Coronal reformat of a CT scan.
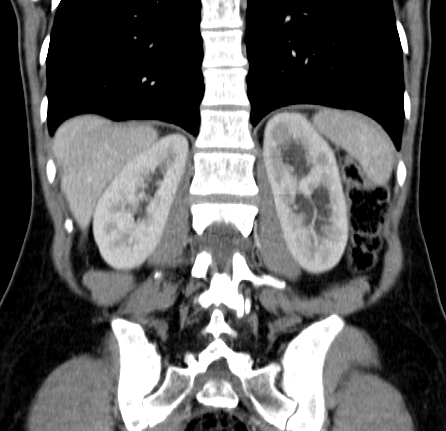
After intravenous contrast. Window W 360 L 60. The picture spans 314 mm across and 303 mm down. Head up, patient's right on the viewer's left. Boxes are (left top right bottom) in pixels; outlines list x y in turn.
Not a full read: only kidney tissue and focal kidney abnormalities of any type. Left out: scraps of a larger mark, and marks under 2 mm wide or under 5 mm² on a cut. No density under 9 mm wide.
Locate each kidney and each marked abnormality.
Right kidney tissue: (91 130 190 271). Left kidney tissue: (261 109 350 275).
No focal abnormality is marked in either kidney on this image.